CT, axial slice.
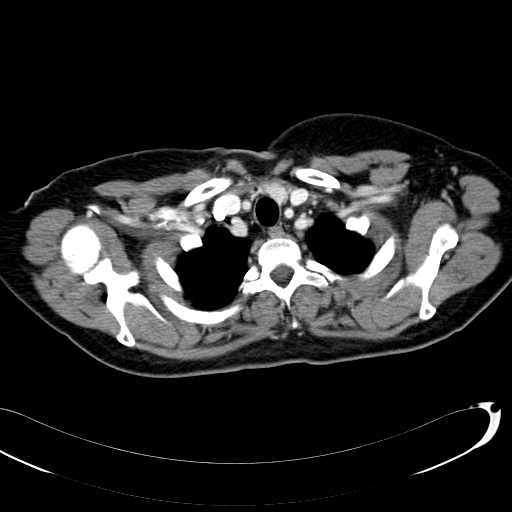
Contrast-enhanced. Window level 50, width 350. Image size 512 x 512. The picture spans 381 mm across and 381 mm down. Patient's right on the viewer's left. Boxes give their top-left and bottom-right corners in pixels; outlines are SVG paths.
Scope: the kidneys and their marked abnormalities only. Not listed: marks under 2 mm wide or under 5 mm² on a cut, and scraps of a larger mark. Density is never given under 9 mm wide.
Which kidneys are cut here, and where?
No kidney is on this slice, which lies about 25 cm above the level of the kidneys.
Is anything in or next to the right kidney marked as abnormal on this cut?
No.
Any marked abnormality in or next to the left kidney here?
No.